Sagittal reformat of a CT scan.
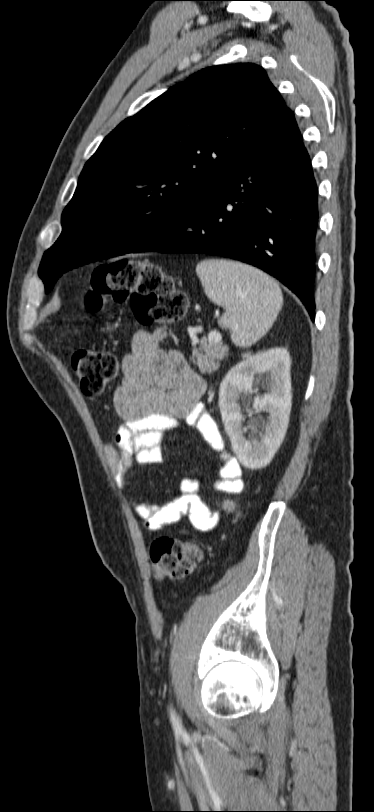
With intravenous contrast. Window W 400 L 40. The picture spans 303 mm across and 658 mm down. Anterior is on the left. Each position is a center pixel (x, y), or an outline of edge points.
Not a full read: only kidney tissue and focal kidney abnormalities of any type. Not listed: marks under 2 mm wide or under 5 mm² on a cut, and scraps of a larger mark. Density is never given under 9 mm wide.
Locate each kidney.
Left kidney tissue: outline (275, 348) (284, 348) (288, 350) (291, 357) (291, 413) (288, 419) (286, 434) (283, 438) (281, 446) (273, 457) (272, 461) (265, 468) (261, 468) (259, 470) (250, 470) (248, 468) (245, 468) (240, 463) (238, 457) (231, 447) (229, 438) (225, 433) (222, 422) (222, 416) (220, 414) (219, 409) (220, 384) (223, 382) (223, 379) (228, 374) (228, 372) (241, 361) (258, 353) (264, 352) (266, 350) (273, 350).
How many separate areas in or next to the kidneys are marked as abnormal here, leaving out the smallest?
None.
No focal abnormality is marked in the left kidney on this image.